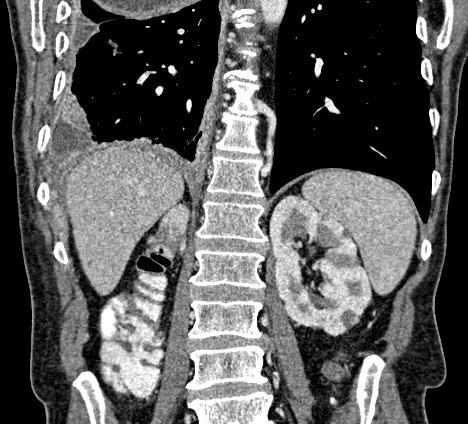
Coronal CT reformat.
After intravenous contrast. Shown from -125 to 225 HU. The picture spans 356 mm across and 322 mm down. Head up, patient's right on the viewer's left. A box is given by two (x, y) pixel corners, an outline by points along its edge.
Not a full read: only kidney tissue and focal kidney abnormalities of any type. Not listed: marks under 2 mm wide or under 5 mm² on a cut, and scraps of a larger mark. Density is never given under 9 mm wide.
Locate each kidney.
The right renal fossa holds no kidney. Left kidney tissue: outline (288, 195) (298, 196) (304, 199) (318, 212) (322, 214) (324, 220) (327, 220) (330, 217) (333, 217) (341, 224) (343, 230) (342, 236) (346, 239) (352, 239) (355, 243) (358, 261) (360, 265) (364, 268) (368, 276) (372, 290) (372, 298) (370, 303) (359, 320) (352, 324) (351, 322) (354, 320) (355, 315) (350, 310) (348, 310) (343, 314) (341, 321) (348, 327) (347, 331) (342, 334) (330, 335) (320, 328) (298, 325) (292, 320) (288, 314) (287, 309) (285, 307) (285, 303) (280, 296) (279, 289) (276, 283) (276, 260) (274, 251) (272, 249) (270, 225) (271, 218) (275, 208) (281, 200).
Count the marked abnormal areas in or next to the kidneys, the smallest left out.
Three.
Focal abnormality of the left kidney, lateral upper pole, 0.5 x 0.5 cm, at (321, 214)-(330, 221).
Focal abnormality of the left kidney, lateral lower pole, 1.2 x 1.0 cm, at (340, 309)-(356, 327); attenuation near 30 HU, darker than the nearby kidney tissue (about 150 HU).
Focal abnormality of the left kidney, lateral part, 0.6 x 0.5 cm, at (341, 230)-(350, 240).